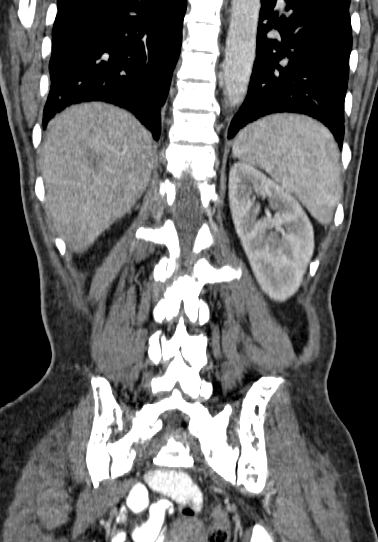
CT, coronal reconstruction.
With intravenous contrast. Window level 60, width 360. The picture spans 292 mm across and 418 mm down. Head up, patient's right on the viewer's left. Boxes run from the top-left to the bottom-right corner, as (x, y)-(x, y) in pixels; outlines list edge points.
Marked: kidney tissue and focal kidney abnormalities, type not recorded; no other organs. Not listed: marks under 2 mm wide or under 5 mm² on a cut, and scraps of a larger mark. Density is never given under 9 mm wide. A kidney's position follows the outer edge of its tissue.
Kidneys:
No right kidney on this image. Left kidney (227, 159)-(316, 301).
No focal abnormality is marked in the left kidney on this image.